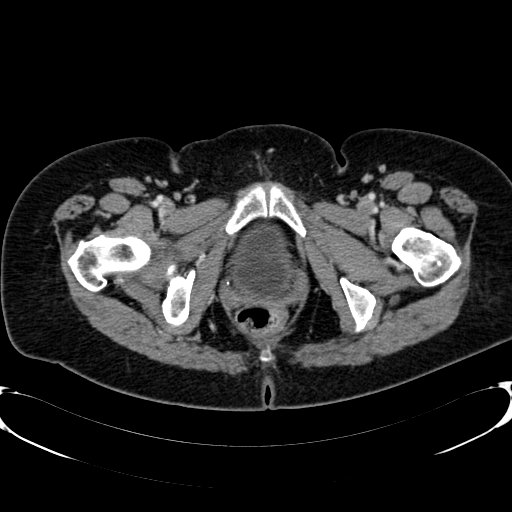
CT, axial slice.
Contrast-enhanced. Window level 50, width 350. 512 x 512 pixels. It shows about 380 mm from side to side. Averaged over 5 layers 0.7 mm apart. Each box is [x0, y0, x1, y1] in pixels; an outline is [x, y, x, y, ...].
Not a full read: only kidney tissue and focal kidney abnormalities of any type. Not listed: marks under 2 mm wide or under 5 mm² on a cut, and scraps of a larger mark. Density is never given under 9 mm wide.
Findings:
The slice lies below the level of the kidney, by roughly 18 cm; no kidney tissue is cut.